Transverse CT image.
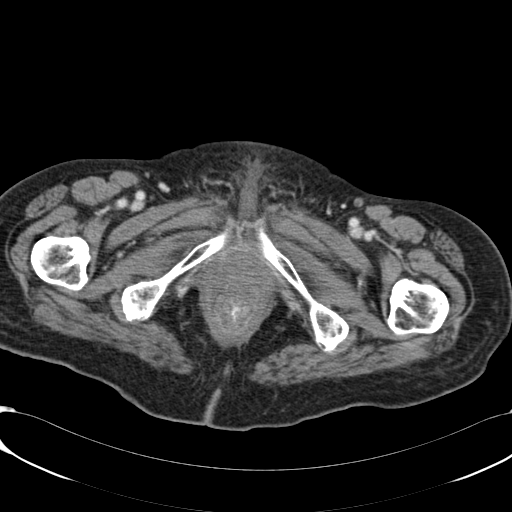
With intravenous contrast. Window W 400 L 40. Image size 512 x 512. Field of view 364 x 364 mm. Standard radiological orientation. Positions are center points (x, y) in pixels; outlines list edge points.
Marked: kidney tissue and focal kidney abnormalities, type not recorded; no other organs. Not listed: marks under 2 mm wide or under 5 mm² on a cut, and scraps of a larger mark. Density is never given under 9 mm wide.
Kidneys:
No kidney is on this slice, which lies roughly 20 cm below the level of the kidneys.